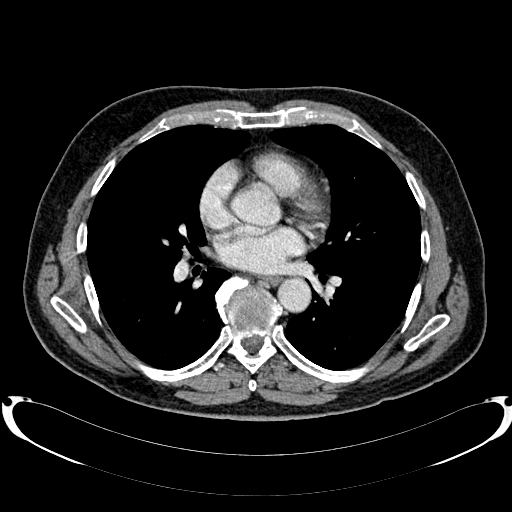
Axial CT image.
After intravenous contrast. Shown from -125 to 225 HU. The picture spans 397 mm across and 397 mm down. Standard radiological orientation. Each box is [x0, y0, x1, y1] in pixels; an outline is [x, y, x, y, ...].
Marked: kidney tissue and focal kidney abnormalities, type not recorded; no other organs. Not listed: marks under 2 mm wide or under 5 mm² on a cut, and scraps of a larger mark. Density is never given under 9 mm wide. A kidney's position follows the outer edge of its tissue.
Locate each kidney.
The slice lies above the level of the kidneys, by about 14 cm; no kidney tissue is cut.
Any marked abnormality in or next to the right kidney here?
No.
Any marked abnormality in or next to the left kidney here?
No.